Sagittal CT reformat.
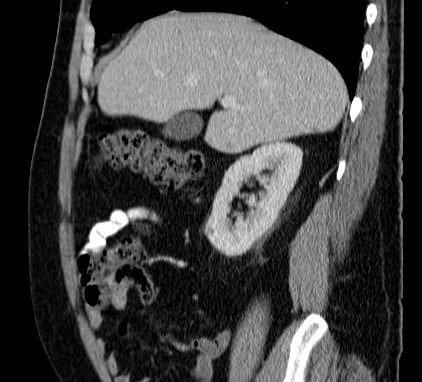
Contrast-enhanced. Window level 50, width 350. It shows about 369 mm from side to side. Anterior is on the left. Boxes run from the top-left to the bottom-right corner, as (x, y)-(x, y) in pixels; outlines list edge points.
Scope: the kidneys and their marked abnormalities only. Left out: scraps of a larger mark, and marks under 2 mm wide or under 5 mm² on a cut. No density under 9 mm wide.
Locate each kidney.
Right kidney tissue: outline (283, 142) (294, 144) (302, 151) (301, 168) (293, 188) (269, 230) (264, 233) (259, 239) (256, 240) (243, 254) (235, 257) (228, 257) (216, 249) (213, 245) (207, 234) (212, 234) (214, 231) (206, 227) (206, 221) (209, 220) (211, 215) (214, 199) (220, 189) (224, 175) (231, 165) (240, 158) (251, 154) (264, 145) (277, 144).
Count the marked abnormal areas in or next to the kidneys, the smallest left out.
One.
10 by 7 mm focal lesion of the right kidney, anterior lower third, at (201, 227)-(215, 236).